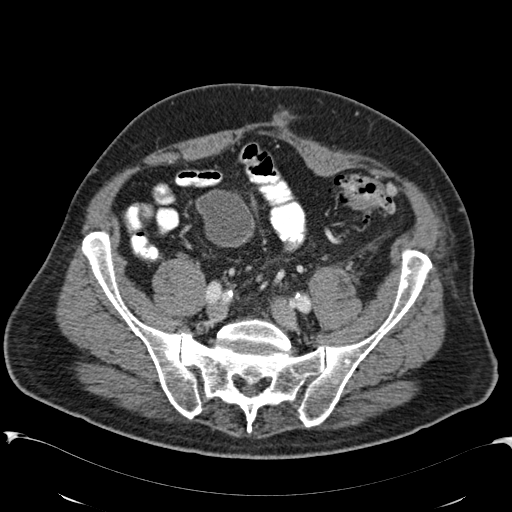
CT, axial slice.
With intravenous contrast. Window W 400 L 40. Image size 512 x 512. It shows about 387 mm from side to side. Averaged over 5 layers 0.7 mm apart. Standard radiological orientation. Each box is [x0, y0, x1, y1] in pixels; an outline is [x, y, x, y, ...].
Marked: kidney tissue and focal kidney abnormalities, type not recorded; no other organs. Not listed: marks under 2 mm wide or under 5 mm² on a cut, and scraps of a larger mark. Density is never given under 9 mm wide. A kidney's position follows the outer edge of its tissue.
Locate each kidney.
This slice is about 9 cm below the level of the kidneys and shows no kidney.
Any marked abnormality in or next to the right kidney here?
No.
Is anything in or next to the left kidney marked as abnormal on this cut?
No.